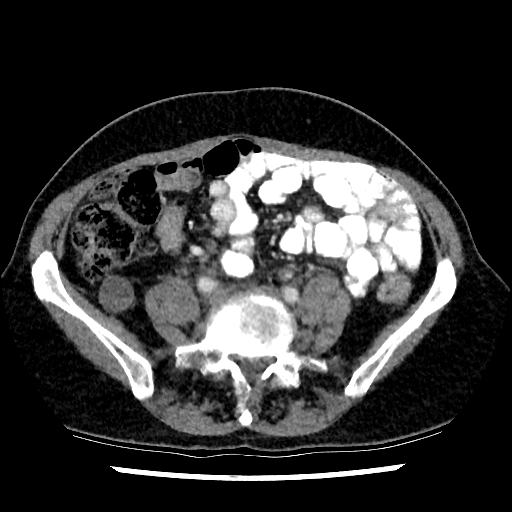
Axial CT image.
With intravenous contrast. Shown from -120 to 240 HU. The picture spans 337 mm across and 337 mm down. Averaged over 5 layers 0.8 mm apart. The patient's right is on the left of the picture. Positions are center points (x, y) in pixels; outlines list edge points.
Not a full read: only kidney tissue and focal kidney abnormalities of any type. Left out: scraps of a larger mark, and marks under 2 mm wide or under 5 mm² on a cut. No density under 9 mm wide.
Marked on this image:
The slice lies below the level of the kidneys, by roughly 4 cm; no kidney tissue is cut.